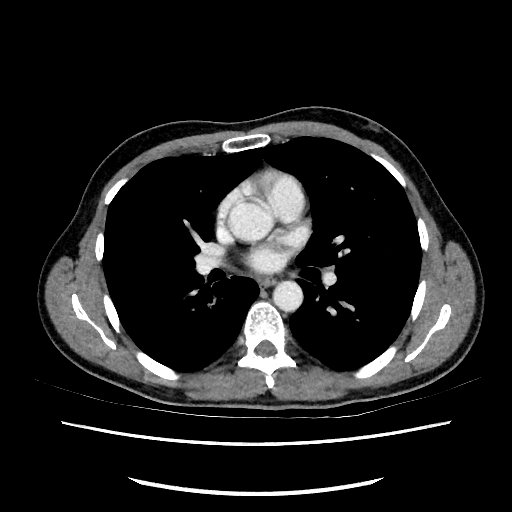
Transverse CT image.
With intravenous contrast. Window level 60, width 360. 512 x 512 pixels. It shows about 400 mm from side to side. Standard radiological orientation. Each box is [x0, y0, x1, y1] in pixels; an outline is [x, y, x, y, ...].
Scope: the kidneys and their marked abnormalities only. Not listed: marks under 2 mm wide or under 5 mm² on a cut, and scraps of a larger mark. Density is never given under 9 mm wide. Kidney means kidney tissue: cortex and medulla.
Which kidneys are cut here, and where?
This slice is about 15 cm above the level of the kidneys and shows no kidney.
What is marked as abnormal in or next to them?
None.